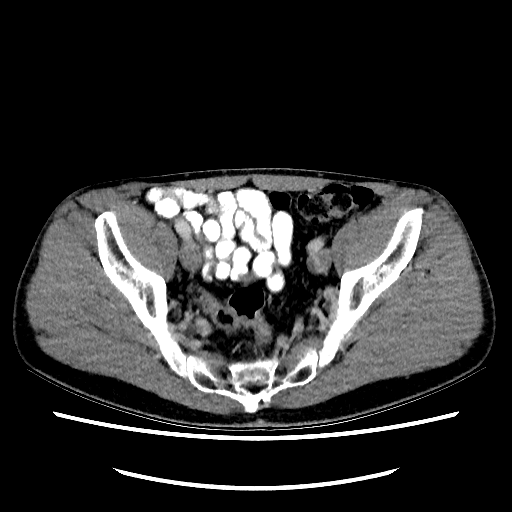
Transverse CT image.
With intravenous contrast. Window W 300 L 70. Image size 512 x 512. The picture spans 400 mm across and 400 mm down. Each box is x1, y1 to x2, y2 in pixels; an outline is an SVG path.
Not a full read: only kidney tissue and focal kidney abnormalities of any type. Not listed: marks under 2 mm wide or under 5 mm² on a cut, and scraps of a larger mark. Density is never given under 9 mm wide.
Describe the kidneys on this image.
No kidney is on this slice, which lies about 14 cm below the level of the kidneys.